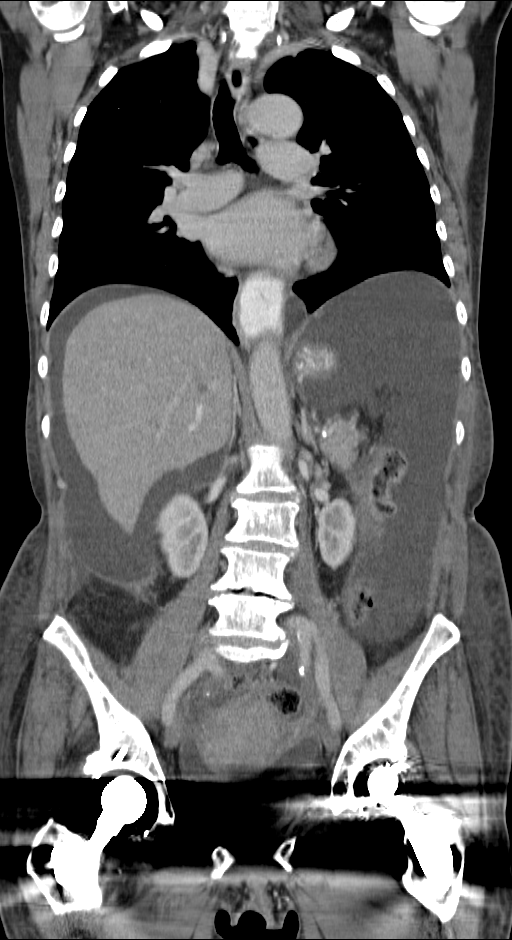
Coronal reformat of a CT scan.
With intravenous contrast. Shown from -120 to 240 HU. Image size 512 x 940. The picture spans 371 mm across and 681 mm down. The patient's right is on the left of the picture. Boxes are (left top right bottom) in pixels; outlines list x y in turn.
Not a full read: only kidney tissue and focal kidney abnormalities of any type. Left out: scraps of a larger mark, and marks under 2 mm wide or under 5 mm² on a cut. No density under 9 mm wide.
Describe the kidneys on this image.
Right kidney (156 492 210 582). Left kidney (315 495 356 568).
No focal abnormality is marked in either kidney on this image.